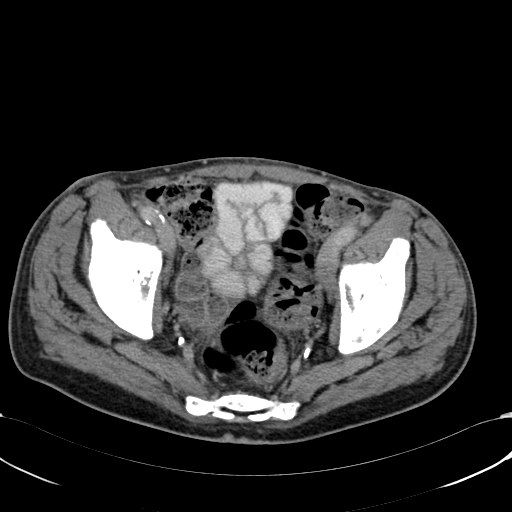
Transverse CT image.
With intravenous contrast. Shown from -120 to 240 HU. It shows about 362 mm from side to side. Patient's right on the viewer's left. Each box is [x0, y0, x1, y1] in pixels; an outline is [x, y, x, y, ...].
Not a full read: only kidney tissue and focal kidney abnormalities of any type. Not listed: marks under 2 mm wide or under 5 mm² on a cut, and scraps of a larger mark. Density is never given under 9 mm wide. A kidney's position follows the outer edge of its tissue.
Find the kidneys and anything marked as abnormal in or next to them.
No kidney is on this slice, which lies roughly 12 cm below the level of the kidneys.